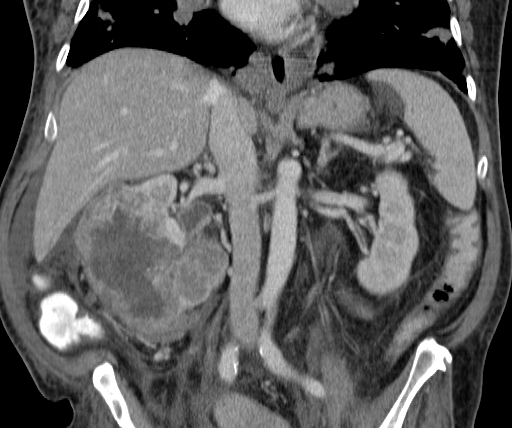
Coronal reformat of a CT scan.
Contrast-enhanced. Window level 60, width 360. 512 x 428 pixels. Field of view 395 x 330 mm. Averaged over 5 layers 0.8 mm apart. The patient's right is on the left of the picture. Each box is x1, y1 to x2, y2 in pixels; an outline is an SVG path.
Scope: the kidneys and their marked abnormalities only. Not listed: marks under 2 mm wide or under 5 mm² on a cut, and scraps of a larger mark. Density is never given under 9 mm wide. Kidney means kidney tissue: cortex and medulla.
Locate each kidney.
Right kidney tissue: outline M163 174L174 175L175 180L178 184L176 188V196L174 204L166 212H161L158 208L151 204L150 201L155 199L149 194L143 193L137 190L144 182L153 177Z. Left kidney tissue: x1=355 y1=169 x2=421 y2=296.
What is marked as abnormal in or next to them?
The right kidney has a focal abnormality of 132 mm, outline M114 181H121L128 185H131L137 191L146 192L150 194L155 200H152L150 202L154 206H156L163 212H168V215L175 220L181 229L188 230L187 236L190 241H194L197 237H207L216 245H219L221 247L222 251L228 259L223 275V283L221 288L209 299V301L203 304L213 306L210 309L212 311L211 315L208 317H202L196 325L184 337L179 340H174L166 344H147L144 342H140L144 339L139 336L129 334L123 331V326L118 321L114 320L115 318L111 313L101 310V307L98 304L90 303L83 299L90 286L83 269L82 263L84 260L76 258L79 252L74 248L75 247L72 244V239L75 234L73 230L77 228V221L84 214L83 210L91 202V199L102 196L105 193V187L109 183Z; attenuation near 45 HU, darker than the nearby kidney tissue (about 85 HU).
No focal abnormality is marked in the left kidney on this image.